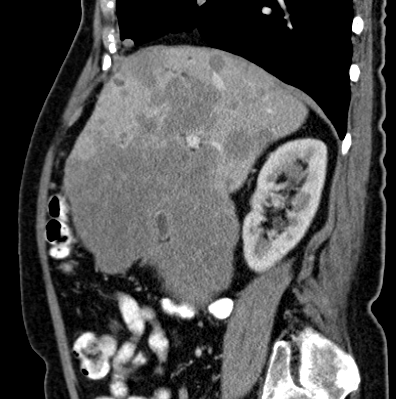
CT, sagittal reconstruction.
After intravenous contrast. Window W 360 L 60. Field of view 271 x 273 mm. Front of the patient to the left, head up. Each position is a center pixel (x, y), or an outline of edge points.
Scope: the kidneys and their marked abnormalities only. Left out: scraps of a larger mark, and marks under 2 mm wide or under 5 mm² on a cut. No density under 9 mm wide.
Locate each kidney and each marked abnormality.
Right kidney tissue: outline (298, 139) (317, 139) (322, 141) (327, 148) (327, 167) (318, 210) (315, 217) (310, 222) (305, 231) (302, 239) (280, 261) (269, 268) (256, 270) (250, 265) (244, 257) (242, 231) (245, 219) (252, 208) (251, 203) (257, 190) (259, 173) (264, 163) (279, 147) (287, 142).
No lesion is recorded in the right kidney on this cut.